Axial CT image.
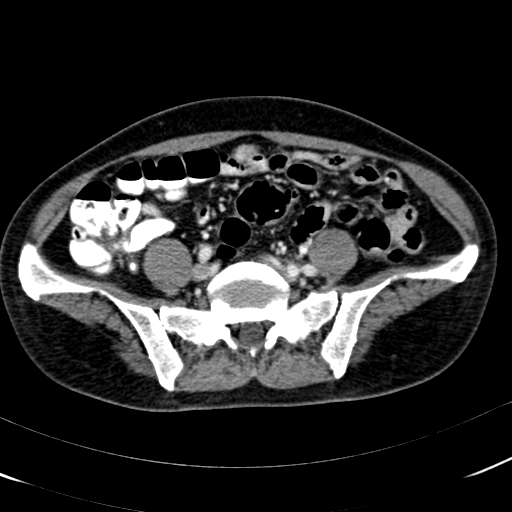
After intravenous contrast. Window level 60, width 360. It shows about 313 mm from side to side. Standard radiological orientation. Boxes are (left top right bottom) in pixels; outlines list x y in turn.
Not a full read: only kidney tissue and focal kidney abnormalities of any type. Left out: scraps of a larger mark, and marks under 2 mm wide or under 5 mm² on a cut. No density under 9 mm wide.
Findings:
The slice lies below the level of the kidneys, by roughly 7 cm; no kidney tissue is cut.